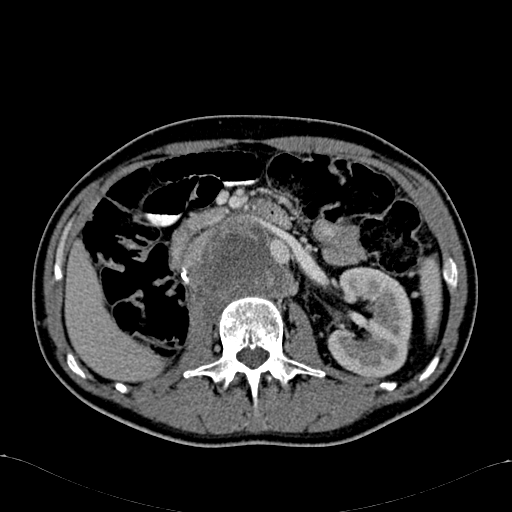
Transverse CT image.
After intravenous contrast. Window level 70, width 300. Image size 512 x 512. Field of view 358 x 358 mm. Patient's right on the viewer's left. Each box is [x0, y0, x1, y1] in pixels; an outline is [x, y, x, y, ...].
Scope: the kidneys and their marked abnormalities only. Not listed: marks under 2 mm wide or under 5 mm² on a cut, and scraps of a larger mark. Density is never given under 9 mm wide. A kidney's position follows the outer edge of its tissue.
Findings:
The right renal fossa holds no kidney. The left renal parenchyma is at [326, 265, 414, 380], cut through its middle third.
No lesion is recorded in the left kidney on this cut.